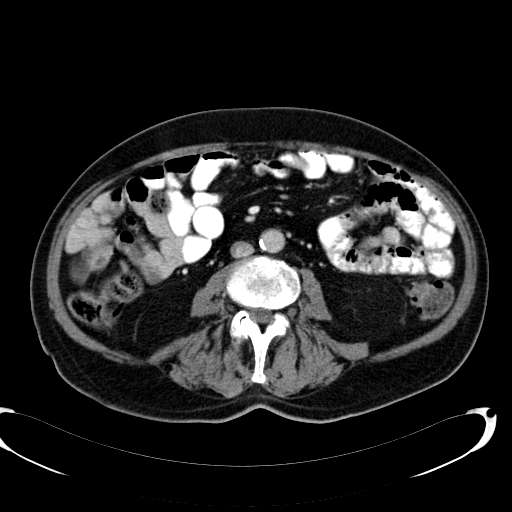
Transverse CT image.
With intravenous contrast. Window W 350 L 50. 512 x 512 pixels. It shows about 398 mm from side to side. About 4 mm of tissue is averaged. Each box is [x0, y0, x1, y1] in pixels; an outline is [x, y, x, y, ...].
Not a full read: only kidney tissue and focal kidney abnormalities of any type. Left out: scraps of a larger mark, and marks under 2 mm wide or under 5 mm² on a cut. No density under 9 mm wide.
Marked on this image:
The slice lies below the level of the kidneys, by less than 3 cm; no kidney tissue is cut.